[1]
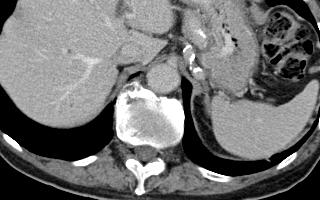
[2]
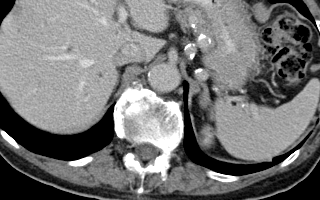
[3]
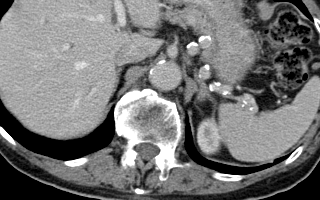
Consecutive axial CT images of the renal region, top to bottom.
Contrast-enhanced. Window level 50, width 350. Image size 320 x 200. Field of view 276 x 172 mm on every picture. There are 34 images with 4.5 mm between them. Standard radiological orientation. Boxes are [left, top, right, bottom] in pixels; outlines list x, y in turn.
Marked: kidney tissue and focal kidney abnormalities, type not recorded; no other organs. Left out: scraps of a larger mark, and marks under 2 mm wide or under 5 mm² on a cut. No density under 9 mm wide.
Left kidney: first seen on image 2. Images 1 to 3: no focal abnormality recorded.
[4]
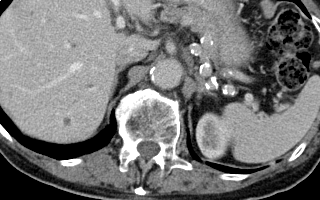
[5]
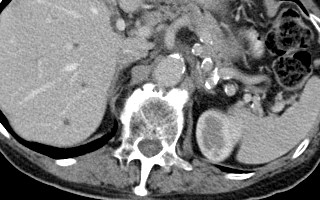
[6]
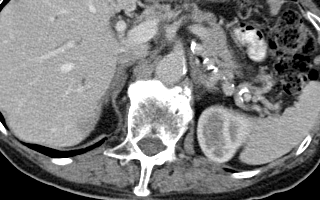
On image 4, left kidney [193, 111, 230, 161].
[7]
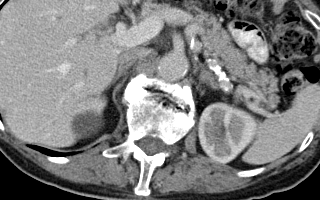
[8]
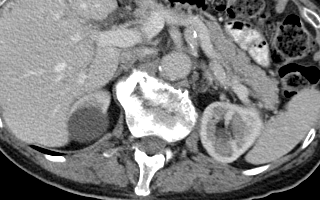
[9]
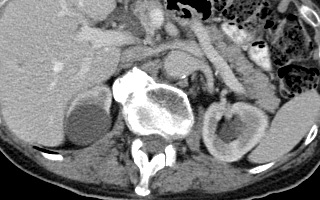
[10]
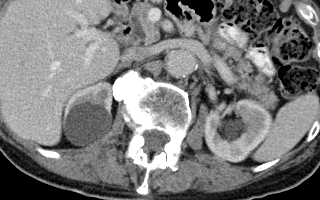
Right kidney: first seen on image 7. Image 7: right kidney [70, 95, 107, 117] and left kidney [196, 100, 258, 166]. The right kidney shows a focal abnormality that goes on past image 10.
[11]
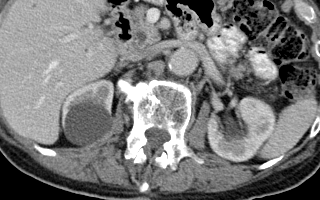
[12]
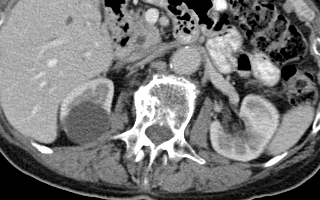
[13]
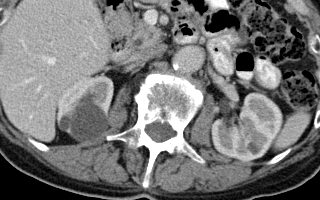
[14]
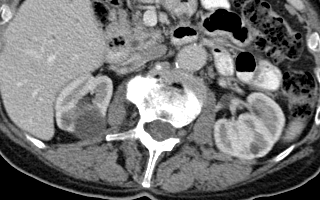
Image 14: right kidney outline [81, 74, 89, 74, 94, 78, 101, 76, 108, 77, 112, 82, 112, 97, 105, 117, 102, 117, 99, 111, 95, 108, 91, 110, 83, 110, 75, 122, 74, 132, 68, 132, 60, 128, 58, 125, 56, 117, 56, 101, 59, 93] and left kidney [212, 90, 287, 161]. Focal abnormality of the left kidney, posterior middle third, 12 by 9 mm, seen from image 13 to 14; on image 13 it is at [246, 141, 261, 155]. A focal abnormality on the right continues beyond image 14.
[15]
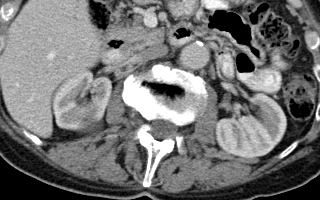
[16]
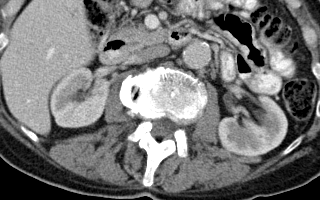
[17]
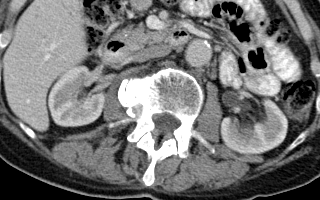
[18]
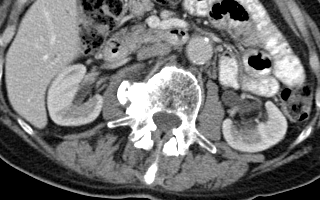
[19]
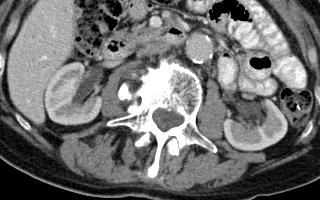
Image 19: right kidney [43, 60, 103, 126] and left kidney [223, 97, 289, 153]. 44 by 38 mm focal abnormality of the right kidney, posterior upper third, on images 7 to 15, widest on image 10 at outline [86, 100, 93, 100, 95, 103, 103, 104, 106, 109, 112, 114, 112, 132, 98, 142, 92, 143, 86, 147, 78, 147, 76, 145, 71, 144, 68, 141, 66, 133, 63, 128, 63, 123, 71, 107, 74, 104]; mean about 5 HU, near water density.
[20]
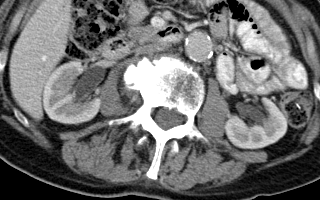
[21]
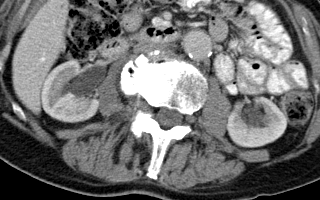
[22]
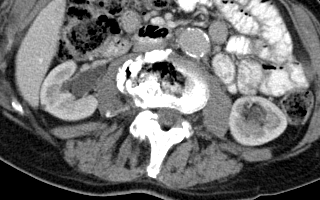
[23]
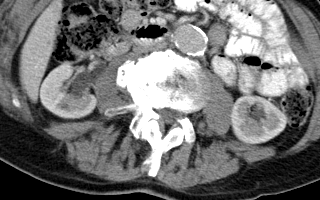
On image 22, right kidney [38, 59, 100, 123] and left kidney [227, 93, 290, 149]. 6 by 5 mm focal abnormality of the right kidney, posterolateral part, at the junction of the lower third and middle third, seen on image 22, [39, 103, 47, 112].
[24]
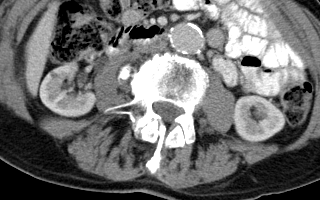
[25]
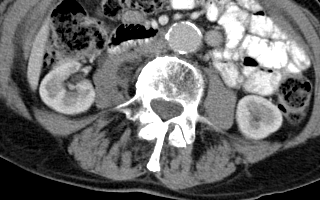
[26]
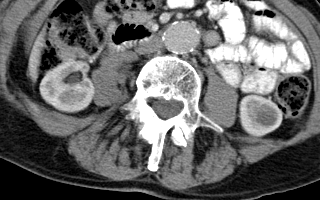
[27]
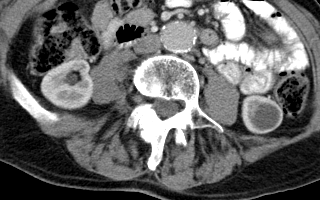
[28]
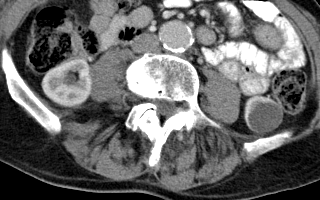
On image 26, right kidney [38, 57, 96, 115] and left kidney [238, 93, 285, 138]. 8 by 5 mm focal abnormality of the right kidney, anterolateral part, at the junction of the lower third and middle third, seen on image 24, [49, 72, 60, 80]. 5 by 4 mm focal abnormality of the right kidney, anteromedial lower third, seen on image 26, [82, 64, 88, 70]. The left kidney shows a focal abnormality that goes on past image 28.
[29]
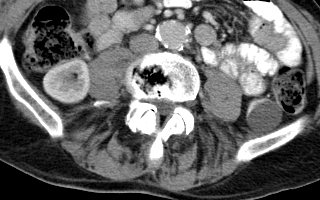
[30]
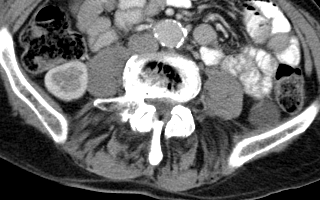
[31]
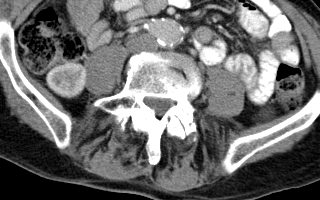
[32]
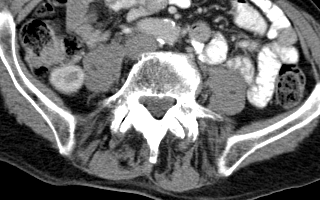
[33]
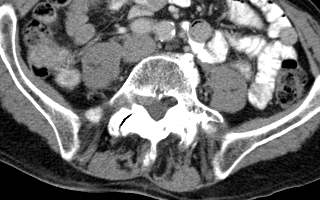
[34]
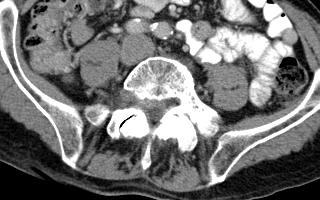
Image 32: right kidney [48, 61, 87, 96]. 6 by 5 mm focal abnormality of the right kidney, lateral lower third, seen on image 31, [55, 79, 61, 85]. The left kidney has a focal abnormality of 32 by 26 mm, lower third, on images 26 to 31, widest on image 29 at outline [266, 100, 271, 100, 277, 103, 282, 108, 282, 120, 281, 123, 271, 131, 256, 132, 252, 130, 249, 126, 247, 122, 247, 117, 253, 108]; about 10 HU inside, near water density, lower than the kidney tissue beside it (about 105 HU). Left kidney: last seen on image 29. The right kidney ends on image 33.
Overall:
Right kidney: about 13 cm long, about 140 mL of kidney tissue, five marked focal abnormalities.
Left kidney: about 13.5 cm long, about 170 mL of kidney tissue, two marked focal abnormalities.